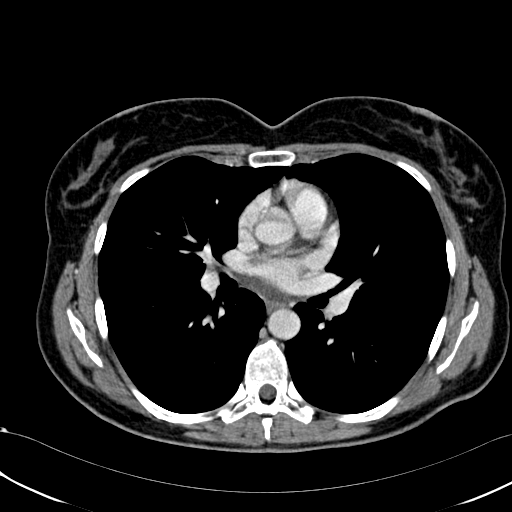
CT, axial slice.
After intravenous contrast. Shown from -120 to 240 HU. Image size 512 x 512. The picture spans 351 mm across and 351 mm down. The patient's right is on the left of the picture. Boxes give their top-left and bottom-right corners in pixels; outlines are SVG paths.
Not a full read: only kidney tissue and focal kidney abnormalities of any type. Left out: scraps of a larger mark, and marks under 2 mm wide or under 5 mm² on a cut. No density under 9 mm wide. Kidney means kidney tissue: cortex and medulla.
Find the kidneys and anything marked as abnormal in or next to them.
This slice is about 12 cm above the level of the kidneys and shows no kidney.